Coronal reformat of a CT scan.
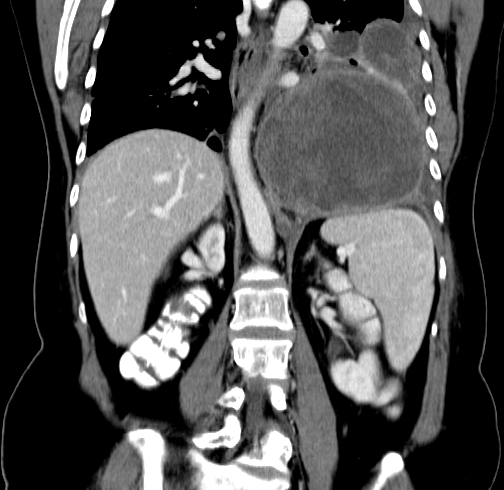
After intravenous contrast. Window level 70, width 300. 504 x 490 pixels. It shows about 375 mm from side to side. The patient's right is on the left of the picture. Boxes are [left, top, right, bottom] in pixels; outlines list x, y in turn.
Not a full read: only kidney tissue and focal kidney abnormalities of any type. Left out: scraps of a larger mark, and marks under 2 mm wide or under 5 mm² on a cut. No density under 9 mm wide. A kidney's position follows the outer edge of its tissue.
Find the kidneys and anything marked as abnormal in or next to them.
Right kidney tissue: outline [213, 224, 220, 225, 225, 234, 224, 237, 225, 261, 222, 269, 218, 272, 213, 272, 205, 263, 198, 248, 199, 240, 202, 234, 205, 232, 205, 230]. Left kidney tissue: outline [366, 353, 375, 355, 375, 357, 378, 360, 380, 374, 378, 377, 378, 382, 375, 387, 375, 396, 370, 401, 361, 403, 354, 400, 347, 393, 338, 389, 335, 385, 335, 382, 330, 371, 337, 362, 357, 362, 362, 355].
No focal abnormality is marked in either kidney on this image.